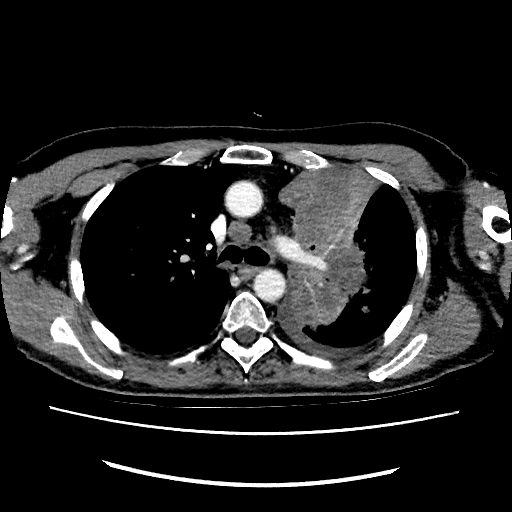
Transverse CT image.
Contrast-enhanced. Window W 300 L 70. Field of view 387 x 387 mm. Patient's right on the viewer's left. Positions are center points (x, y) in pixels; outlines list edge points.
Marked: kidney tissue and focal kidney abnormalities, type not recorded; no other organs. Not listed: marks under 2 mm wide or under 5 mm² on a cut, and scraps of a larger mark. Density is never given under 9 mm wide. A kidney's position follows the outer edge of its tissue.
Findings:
No kidney is on this slice, which lies roughly 19 cm above the level of the kidney.